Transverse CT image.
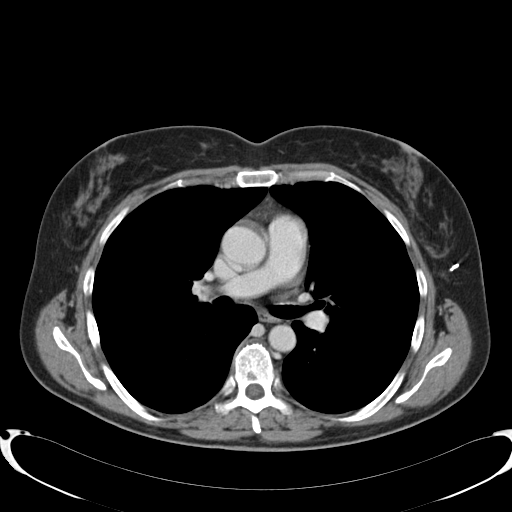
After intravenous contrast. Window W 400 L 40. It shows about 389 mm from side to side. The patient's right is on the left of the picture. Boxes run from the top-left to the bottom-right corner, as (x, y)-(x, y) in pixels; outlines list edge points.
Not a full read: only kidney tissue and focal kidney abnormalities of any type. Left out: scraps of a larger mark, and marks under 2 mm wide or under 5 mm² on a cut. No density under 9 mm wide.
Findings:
The slice lies above the level of the kidneys, by about 13 cm; no kidney tissue is cut.